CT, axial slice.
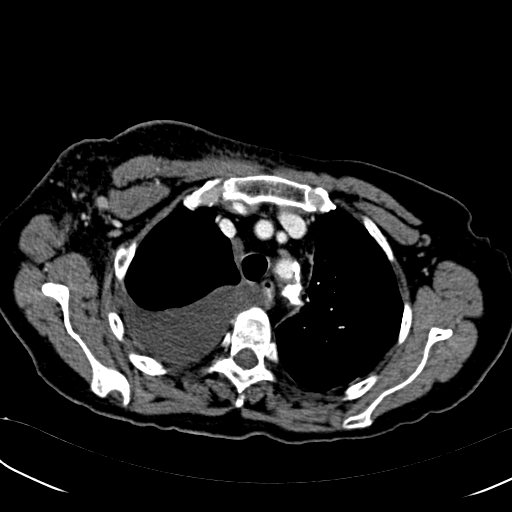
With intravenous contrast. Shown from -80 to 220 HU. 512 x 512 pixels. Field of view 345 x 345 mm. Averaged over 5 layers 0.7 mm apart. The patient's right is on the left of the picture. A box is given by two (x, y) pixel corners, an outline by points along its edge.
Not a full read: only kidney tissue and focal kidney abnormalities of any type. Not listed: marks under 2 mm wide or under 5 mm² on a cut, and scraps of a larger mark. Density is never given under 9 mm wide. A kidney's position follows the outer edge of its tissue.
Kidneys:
The slice lies above the level of the kidney, by about 20 cm; no kidney tissue is cut.